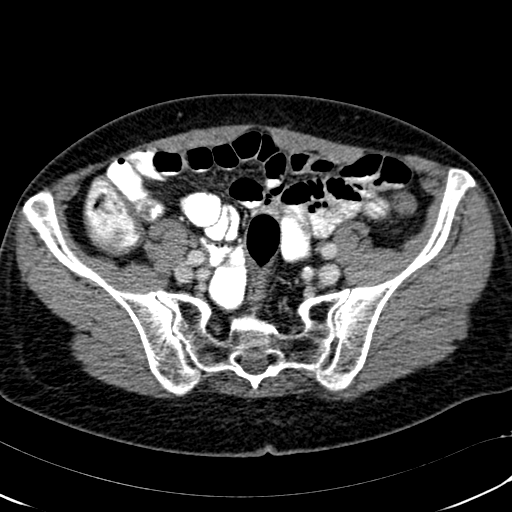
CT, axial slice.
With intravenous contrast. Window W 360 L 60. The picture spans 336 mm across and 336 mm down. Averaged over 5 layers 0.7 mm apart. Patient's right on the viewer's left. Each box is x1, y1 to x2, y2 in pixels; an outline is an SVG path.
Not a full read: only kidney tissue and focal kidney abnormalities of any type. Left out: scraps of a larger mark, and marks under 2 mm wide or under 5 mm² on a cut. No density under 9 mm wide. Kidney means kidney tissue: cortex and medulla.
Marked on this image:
No kidney is on this slice, which lies about 8 cm below the level of the kidneys.